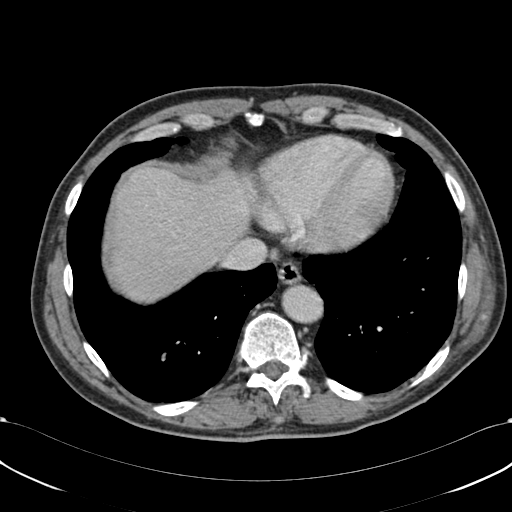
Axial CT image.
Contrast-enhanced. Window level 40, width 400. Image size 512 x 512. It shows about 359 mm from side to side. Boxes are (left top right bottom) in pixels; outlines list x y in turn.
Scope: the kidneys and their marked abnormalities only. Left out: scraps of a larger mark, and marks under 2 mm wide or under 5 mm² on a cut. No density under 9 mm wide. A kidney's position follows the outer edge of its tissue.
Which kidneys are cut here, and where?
This slice is about 7 cm above the level of the kidneys and shows no kidney.
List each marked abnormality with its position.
None.